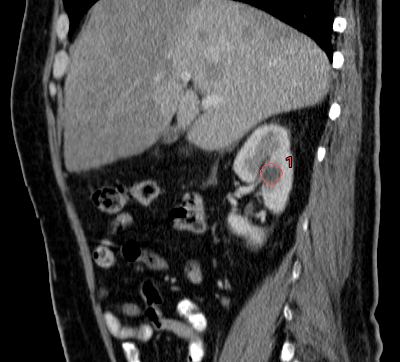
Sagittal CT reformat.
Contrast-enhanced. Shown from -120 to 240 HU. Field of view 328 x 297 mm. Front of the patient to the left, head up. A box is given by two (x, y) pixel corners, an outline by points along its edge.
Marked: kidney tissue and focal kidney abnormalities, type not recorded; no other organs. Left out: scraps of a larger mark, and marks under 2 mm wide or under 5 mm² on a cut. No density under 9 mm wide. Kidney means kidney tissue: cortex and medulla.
Right kidney tissue: in two parts, outline (235, 212) (245, 217) (254, 227) (258, 227) (263, 231) (263, 239) (261, 243) (258, 245) (253, 245) (246, 238) (237, 235) (231, 230) (229, 223) (229, 216) (231, 213) and outline (272, 122) (278, 123) (283, 129) (287, 131) (291, 158) (294, 163) (293, 183) (291, 185) (290, 194) (287, 199) (285, 207) (278, 213) (270, 211) (265, 206) (263, 201) (262, 188) (264, 183) (274, 183) (276, 181) (281, 174) (280, 170) (272, 164) (265, 162) (259, 169) (259, 174) (261, 177) (249, 183) (243, 181) (235, 173) (234, 169) (234, 163) (237, 155) (253, 133) (265, 123).
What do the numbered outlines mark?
1. 16 by 15 mm lesion of the right kidney, about 10 HU inside, close to water in density.
Marked but not outlined on the picture:
Lesion of the right kidney, at (268, 131)-(275, 136); only its edge is cut here.